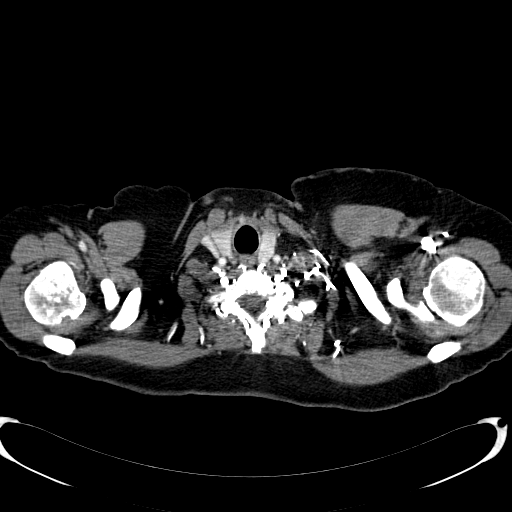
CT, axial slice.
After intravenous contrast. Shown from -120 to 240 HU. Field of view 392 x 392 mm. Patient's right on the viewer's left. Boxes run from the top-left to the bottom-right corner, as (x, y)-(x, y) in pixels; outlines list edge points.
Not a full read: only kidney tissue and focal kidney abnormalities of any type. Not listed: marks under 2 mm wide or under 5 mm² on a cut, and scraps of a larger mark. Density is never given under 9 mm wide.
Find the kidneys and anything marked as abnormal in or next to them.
No kidney is on this slice, which lies about 29 cm above the level of the kidneys.